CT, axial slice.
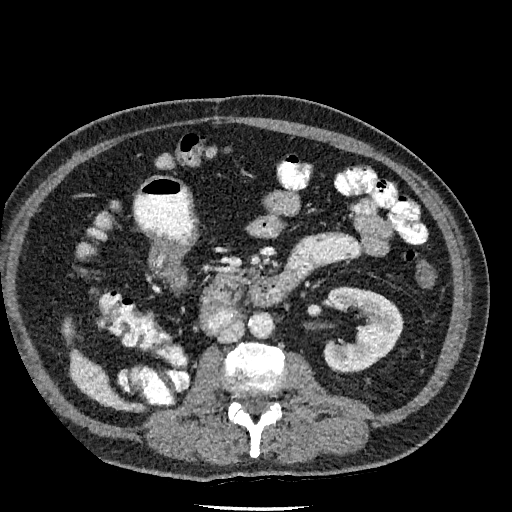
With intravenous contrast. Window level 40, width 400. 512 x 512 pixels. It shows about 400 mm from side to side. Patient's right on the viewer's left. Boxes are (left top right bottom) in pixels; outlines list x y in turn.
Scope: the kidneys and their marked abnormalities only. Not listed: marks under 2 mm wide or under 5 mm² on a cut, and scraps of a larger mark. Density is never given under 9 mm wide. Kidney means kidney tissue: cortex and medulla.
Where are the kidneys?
The right renal fossa holds no kidney. Left kidney tissue: (323 286 404 373), cut through its middle third.
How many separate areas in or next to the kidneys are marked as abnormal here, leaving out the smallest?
None.
No focal abnormality is marked in the left kidney on this image.